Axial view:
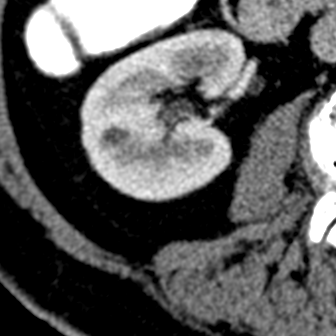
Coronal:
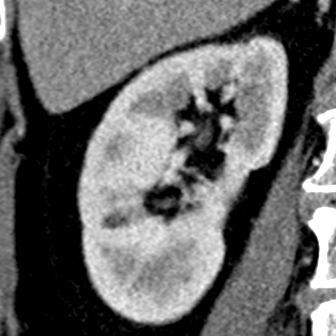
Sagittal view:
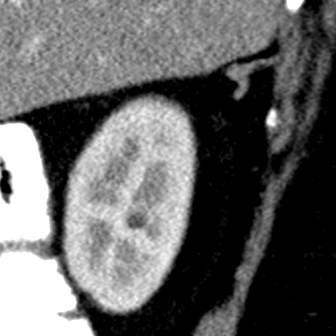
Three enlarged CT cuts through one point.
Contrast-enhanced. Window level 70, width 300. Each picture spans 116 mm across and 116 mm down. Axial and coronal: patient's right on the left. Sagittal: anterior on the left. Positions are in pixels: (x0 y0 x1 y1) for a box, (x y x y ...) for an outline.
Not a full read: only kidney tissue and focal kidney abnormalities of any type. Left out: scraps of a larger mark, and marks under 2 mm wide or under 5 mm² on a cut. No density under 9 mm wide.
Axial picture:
Right kidney tissue: outline (196 29 228 31 243 45 244 62 239 76 239 90 236 93 226 93 223 97 212 99 201 90 201 84 196 79 190 80 186 84 179 86 169 87 168 90 159 93 152 99 154 101 157 101 158 105 156 121 159 132 166 138 172 135 183 124 191 122 206 122 211 124 211 126 214 129 219 130 229 142 230 160 223 171 211 182 197 187 195 190 189 191 185 196 163 199 132 197 130 194 121 191 118 187 110 185 103 179 101 175 97 173 93 162 89 159 89 153 84 147 82 140 81 105 83 101 87 99 87 93 93 89 95 81 100 78 109 67 113 67 115 63 123 61 125 57 141 53 143 49 149 45 155 45 163 39 178 37 182 33).
9 mm lesion of the right kidney, lateral part, outline (111 126 116 126 118 128 125 129 127 131 127 136 124 137 117 144 107 145 103 142 102 137 104 131).
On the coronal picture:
Right kidney tissue: outline (259 37 269 37 278 41 286 56 288 76 287 109 281 139 276 145 275 152 265 166 254 171 244 180 241 187 230 200 222 222 224 255 218 273 207 291 188 314 180 319 162 325 147 325 128 319 117 312 97 290 89 272 87 259 83 249 83 225 77 204 77 189 87 162 87 147 113 102 127 85 147 68 171 56 186 53 202 46 235 44).
Lesion of the right kidney, lateral part, 9 mm, at (100 212 130 231).
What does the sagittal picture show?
Right kidney tissue: outline (145 99 168 103 176 107 187 119 194 138 194 176 183 236 171 265 160 284 143 304 124 313 114 313 101 308 80 287 72 274 66 253 65 219 68 185 79 157 102 124 125 106).
Lesion of the right kidney, 7 mm, at (124 212 148 231).
Axial (100 124 129 147), coronal (100 212 130 231) and sagittal (124 212 148 231) show the same lesion: right kidney, lateral part, at the junction of the lower pole and interpolar region, 9 x 7 x 5 mm (transverse x AP x craniocaudal).